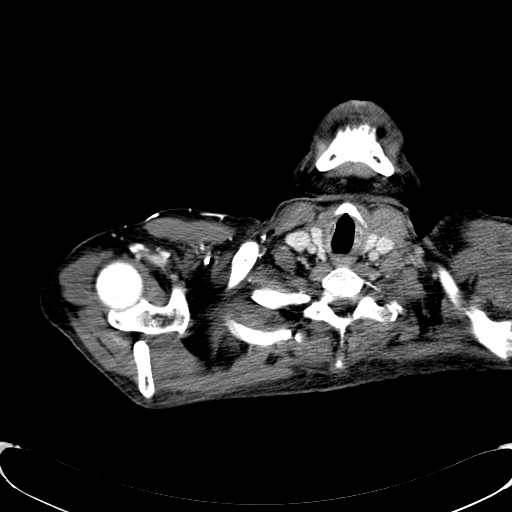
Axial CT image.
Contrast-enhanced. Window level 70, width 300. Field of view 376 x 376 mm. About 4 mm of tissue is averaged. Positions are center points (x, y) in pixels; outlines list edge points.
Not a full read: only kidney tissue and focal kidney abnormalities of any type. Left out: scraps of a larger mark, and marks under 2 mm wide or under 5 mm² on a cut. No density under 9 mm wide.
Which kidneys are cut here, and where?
The slice lies above the level of the kidneys, by about 26 cm; no kidney tissue is cut.
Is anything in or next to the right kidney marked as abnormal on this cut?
No.
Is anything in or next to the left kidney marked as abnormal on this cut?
No.